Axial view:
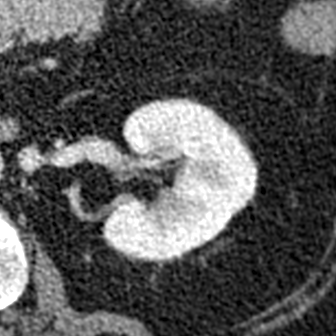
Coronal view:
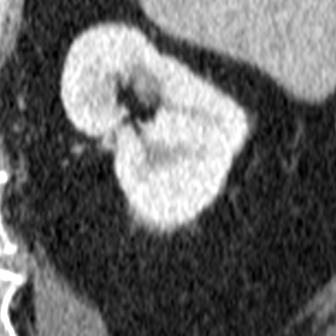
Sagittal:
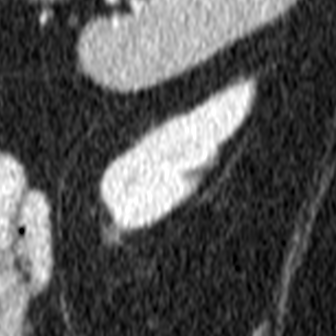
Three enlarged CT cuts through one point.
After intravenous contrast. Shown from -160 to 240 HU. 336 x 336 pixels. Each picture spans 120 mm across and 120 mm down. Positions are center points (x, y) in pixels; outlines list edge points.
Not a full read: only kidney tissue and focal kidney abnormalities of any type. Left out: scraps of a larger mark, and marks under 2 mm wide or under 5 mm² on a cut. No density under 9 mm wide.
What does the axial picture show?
Left kidney tissue: outline (166, 99) (190, 99) (194, 104) (206, 106) (210, 110) (214, 110) (215, 113) (221, 117) (238, 136) (241, 137) (244, 146) (248, 150) (248, 157) (252, 159) (253, 164) (257, 166) (257, 179) (252, 198) (250, 198) (246, 204) (237, 211) (222, 232) (213, 239) (208, 240) (206, 244) (202, 246) (193, 248) (182, 257) (175, 257) (173, 259) (145, 259) (143, 257) (126, 255) (124, 251) (117, 248) (112, 241) (106, 237) (106, 218) (116, 206) (117, 200) (136, 198) (138, 200) (142, 200) (144, 204) (155, 204) (156, 201) (162, 197) (165, 190) (170, 189) (175, 184) (176, 174) (178, 172) (178, 160) (174, 156) (157, 154) (155, 151) (153, 154) (148, 154) (146, 150) (140, 150) (128, 143) (125, 136) (125, 127) (128, 119) (130, 119) (139, 108) (150, 106) (152, 104) (162, 104); the slice crosses its interpolar region.
The left kidney shows no marked lesion here.
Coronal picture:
Left kidney tissue: outline (98, 26) (127, 26) (131, 28) (141, 35) (148, 43) (151, 43) (156, 51) (176, 60) (189, 69) (195, 76) (199, 77) (207, 84) (214, 86) (219, 93) (224, 94) (231, 99) (237, 108) (243, 111) (245, 115) (247, 129) (246, 139) (228, 169) (221, 191) (189, 224) (178, 225) (173, 229) (163, 229) (157, 225) (149, 225) (141, 217) (137, 216) (122, 186) (117, 181) (115, 173) (113, 150) (120, 146) (104, 143) (84, 132) (78, 131) (65, 111) (62, 101) (62, 76) (68, 54) (80, 35).
The left kidney shows no marked lesion here.
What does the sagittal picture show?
Left kidney tissue: outline (245, 82) (249, 82) (254, 87) (254, 100) (251, 103) (250, 110) (246, 118) (219, 151) (212, 164) (209, 165) (199, 176) (187, 196) (182, 199) (176, 207) (171, 208) (164, 217) (155, 223) (142, 228) (132, 228) (129, 231) (117, 229) (114, 218) (110, 214) (100, 193) (100, 184) (109, 164) (116, 157) (121, 156) (133, 147) (138, 140) (161, 123) (170, 119) (179, 118) (197, 109) (217, 94) (224, 93) (234, 86).
The left kidney shows no marked lesion here.